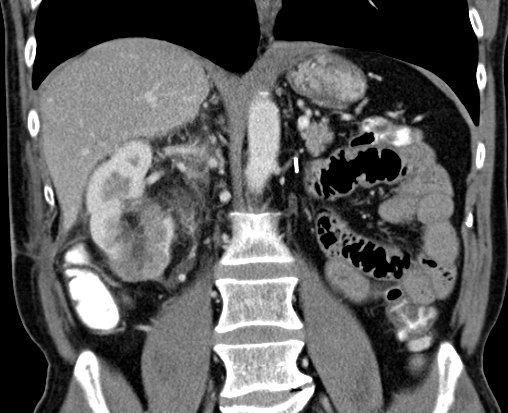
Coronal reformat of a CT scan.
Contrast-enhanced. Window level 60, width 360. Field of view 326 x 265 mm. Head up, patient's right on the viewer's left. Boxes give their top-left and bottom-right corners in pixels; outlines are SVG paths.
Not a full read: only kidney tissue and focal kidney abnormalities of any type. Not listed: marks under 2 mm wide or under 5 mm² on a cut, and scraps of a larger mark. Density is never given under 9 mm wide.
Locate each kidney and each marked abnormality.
Right kidney tissue: in two parts, outline M130 142H140L148 147L151 152L150 166L143 176L141 182L144 191L141 199L140 208L138 210L122 213L119 219L131 228H141L144 226H148V229L144 234L141 235H118L116 232H114L113 233L116 236L108 240L109 243L107 246L110 248L114 243H121L123 245L119 252V257L117 259H110L98 247L90 228L91 213L88 202L87 187L91 176L110 157L113 152L120 146Z and outline M164 218H170L172 220V226L173 227L172 240L170 244V259L166 257L162 250L164 247V239L166 234L164 232L154 229L153 226V224L156 223H160Z. The left kidney is not seen on this cut.
4.7 x 4.1 cm lesion of the right kidney, medial part, outline M151 214L163 218L161 223L155 224L153 226L156 229L166 233L164 241L165 247L162 250L168 258V264L159 276L155 279L142 280L138 282L124 281L114 273L109 262L111 259H116L118 257V253L122 247V245L120 243H116L111 248H107L108 239L116 235L112 232H118L120 235L143 234L147 227L143 225L144 221L142 216Z; average density 60 HU, lower than the kidney tissue beside it (about 115 HU).